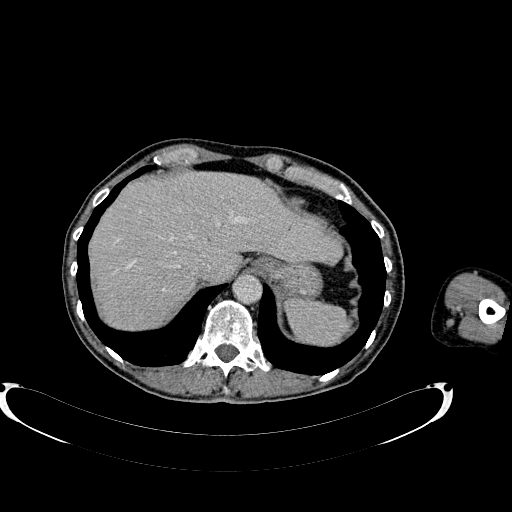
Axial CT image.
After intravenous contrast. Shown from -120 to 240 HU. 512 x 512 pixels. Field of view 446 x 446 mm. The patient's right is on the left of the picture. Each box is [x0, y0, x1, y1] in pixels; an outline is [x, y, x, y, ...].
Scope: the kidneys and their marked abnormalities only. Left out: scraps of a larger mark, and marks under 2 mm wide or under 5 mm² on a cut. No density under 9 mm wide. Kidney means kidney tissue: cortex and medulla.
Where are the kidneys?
No kidney is on this slice, which lies less than 3 cm above the level of the kidneys.
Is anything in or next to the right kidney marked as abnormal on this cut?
No.
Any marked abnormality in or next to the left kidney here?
No.